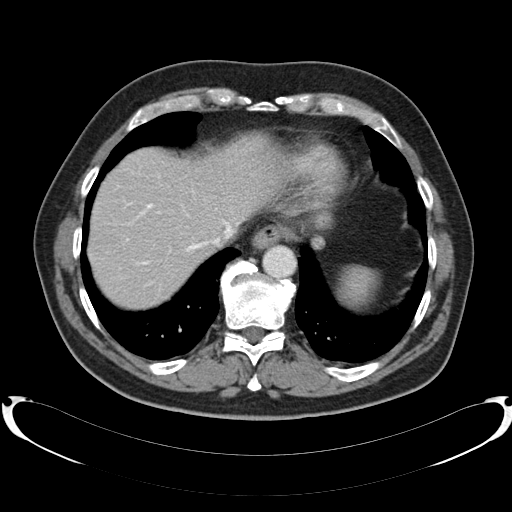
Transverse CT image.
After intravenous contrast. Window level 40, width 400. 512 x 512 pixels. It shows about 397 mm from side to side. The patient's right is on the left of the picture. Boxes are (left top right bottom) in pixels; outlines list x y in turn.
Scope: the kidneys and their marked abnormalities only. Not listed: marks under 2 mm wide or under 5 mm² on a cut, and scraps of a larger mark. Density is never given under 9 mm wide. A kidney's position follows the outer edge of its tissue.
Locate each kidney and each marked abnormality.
The slice lies above the level of the kidneys, by about 7 cm; no kidney tissue is cut.